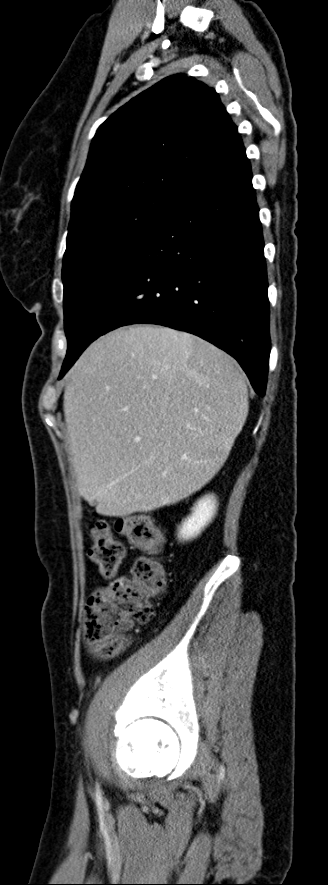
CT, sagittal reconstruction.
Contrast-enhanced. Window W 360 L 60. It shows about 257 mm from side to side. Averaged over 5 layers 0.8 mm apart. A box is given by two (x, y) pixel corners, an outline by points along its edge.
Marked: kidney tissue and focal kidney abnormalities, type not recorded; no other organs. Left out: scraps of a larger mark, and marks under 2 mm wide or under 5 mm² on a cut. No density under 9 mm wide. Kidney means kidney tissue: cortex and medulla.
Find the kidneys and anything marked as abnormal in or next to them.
Right kidney tissue: outline (207, 496) (213, 497) (216, 501) (215, 514) (198, 534) (189, 539) (181, 539) (179, 536) (181, 527) (187, 518) (192, 514) (198, 503) (203, 498).
No focal abnormality is recorded in the right kidney on this cut.